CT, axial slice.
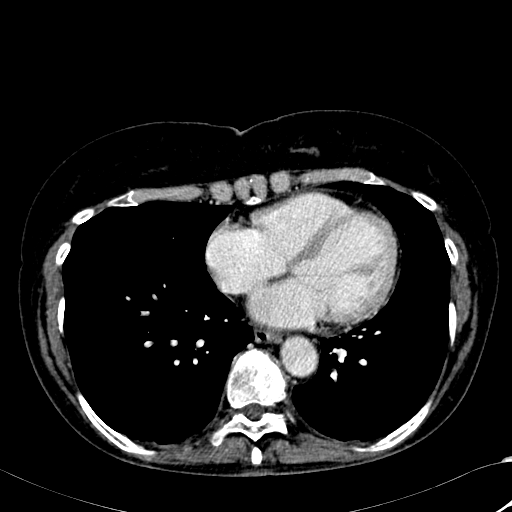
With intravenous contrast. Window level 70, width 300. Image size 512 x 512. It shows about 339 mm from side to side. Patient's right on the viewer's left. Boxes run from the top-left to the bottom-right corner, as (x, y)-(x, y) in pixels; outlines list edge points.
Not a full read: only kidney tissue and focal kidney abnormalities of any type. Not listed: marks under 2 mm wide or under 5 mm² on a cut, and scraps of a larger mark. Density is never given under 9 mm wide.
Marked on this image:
This slice is roughly 8 cm above the level of the kidney and shows no kidney.